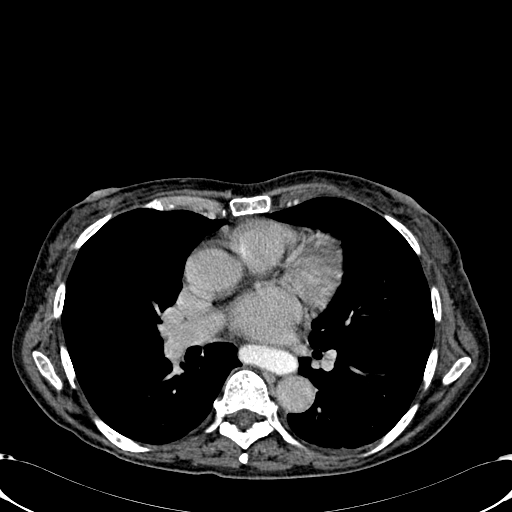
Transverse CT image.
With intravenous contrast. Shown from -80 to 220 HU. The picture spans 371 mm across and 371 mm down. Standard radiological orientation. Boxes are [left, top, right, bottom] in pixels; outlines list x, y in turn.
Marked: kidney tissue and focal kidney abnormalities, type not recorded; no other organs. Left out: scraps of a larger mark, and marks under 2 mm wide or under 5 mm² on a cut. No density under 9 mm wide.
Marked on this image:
The slice lies above the level of the kidneys, by about 16 cm; no kidney tissue is cut.